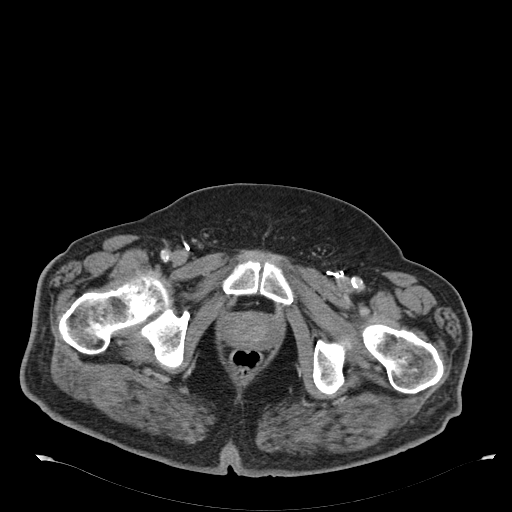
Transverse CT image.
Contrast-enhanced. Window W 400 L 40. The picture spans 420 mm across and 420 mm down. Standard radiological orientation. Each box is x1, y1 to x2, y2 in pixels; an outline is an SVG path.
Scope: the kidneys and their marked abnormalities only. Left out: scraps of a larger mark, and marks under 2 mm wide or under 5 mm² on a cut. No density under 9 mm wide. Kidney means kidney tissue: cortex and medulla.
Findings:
No kidney is on this slice, which lies roughly 22 cm below the level of the kidneys.